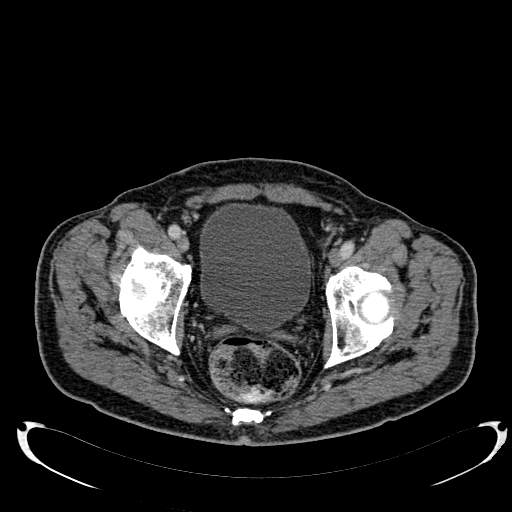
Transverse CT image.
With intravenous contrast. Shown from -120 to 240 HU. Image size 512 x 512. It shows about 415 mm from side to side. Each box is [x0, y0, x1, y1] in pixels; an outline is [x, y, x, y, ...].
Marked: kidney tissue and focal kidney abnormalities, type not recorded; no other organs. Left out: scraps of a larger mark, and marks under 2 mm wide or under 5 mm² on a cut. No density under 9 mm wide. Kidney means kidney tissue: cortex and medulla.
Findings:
This slice is roughly 14 cm below the level of the kidneys and shows no kidney.